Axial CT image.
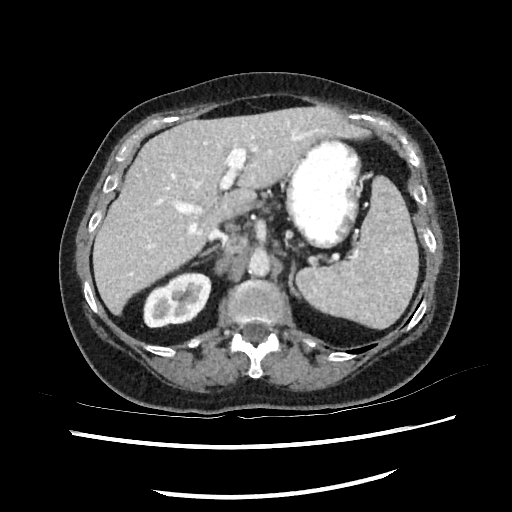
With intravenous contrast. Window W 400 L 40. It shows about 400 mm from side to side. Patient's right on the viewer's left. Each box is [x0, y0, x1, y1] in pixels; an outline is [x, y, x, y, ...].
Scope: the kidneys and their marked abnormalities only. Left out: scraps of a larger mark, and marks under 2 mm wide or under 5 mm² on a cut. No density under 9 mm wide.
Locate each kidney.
Right kidney tissue: [142, 272, 213, 330]; the slice crosses its upper pole. No left kidney on this image.
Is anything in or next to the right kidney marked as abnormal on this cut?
None to list on this cut.
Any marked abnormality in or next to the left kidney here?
No.